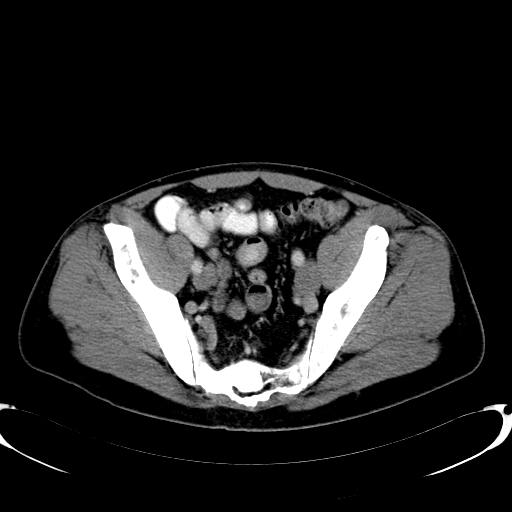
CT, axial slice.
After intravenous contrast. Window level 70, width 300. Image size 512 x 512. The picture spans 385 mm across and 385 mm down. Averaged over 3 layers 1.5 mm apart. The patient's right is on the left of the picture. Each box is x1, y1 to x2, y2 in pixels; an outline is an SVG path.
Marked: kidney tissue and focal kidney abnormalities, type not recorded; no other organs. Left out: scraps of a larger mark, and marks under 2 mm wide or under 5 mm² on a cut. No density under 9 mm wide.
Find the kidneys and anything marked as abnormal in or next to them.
This slice is about 10 cm below the level of the kidneys and shows no kidney.